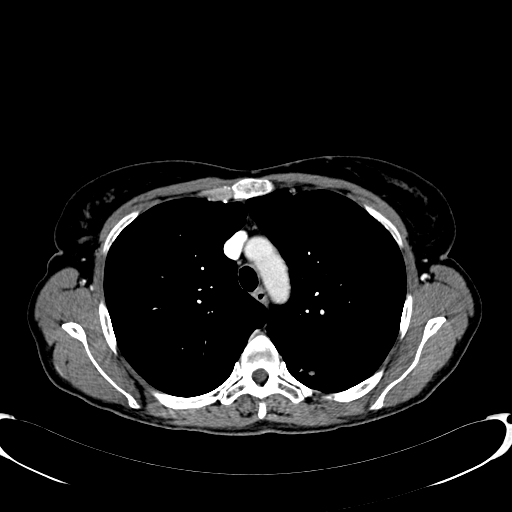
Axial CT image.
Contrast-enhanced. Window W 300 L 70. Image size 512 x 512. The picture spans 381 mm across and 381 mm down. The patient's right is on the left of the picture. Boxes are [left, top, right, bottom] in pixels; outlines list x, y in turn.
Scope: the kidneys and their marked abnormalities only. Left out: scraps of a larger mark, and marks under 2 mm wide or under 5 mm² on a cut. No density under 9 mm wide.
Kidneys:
The slice lies above the level of the kidneys, by roughly 20 cm; no kidney tissue is cut.